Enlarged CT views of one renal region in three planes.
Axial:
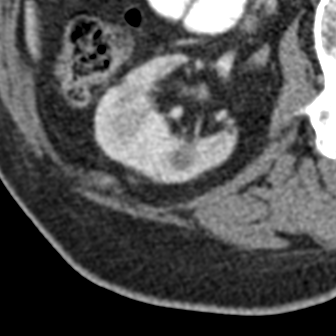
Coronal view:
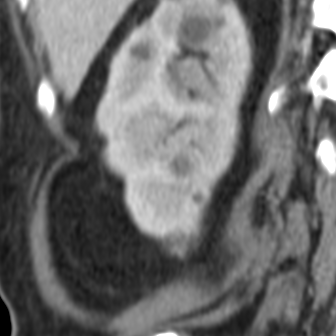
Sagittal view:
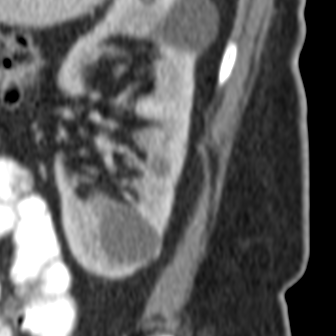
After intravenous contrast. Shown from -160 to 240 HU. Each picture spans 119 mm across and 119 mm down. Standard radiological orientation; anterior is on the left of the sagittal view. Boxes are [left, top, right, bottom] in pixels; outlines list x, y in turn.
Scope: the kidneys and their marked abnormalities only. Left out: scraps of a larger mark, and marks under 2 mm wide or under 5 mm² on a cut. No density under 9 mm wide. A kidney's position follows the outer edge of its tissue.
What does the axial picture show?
Right kidney tissue: outline [167, 54, 181, 54, 184, 56, 183, 59, 186, 63, 182, 64, 158, 81, 158, 90, 152, 96, 151, 108, 164, 116, 164, 123, 168, 126, 170, 135, 173, 136, 176, 141, 188, 144, 199, 142, 202, 138, 213, 136, 216, 132, 224, 130, 231, 130, 237, 138, 232, 149, 232, 153, 228, 155, 225, 161, 218, 163, 217, 166, 211, 168, 209, 172, 199, 174, 197, 178, 188, 180, 186, 183, 149, 183, 152, 180, 144, 174, 140, 174, 136, 172, 134, 168, 124, 166, 123, 163, 114, 161, 111, 157, 108, 157, 96, 141, 96, 110, 99, 108, 101, 99, 107, 95, 107, 91, 120, 85, 142, 64, 151, 62, 153, 58, 165, 56].
8 x 6 mm focal abnormality of the right kidney, posteromedial part, at [169, 145, 194, 170].
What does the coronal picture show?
Right kidney tissue: outline [159, 0, 219, 0, 224, 4, 230, 0, 236, 0, 237, 8, 247, 33, 250, 48, 249, 72, 238, 111, 238, 135, 229, 163, 207, 199, 202, 196, 195, 196, 192, 198, 195, 203, 204, 205, 202, 223, 198, 231, 195, 246, 192, 250, 174, 249, 170, 244, 163, 246, 151, 239, 136, 224, 134, 215, 127, 201, 123, 178, 111, 168, 101, 126, 100, 112, 112, 63, 130, 34, 151, 15, 157, 7].
- Focal abnormality of the right kidney, lateral upper pole, 6 x 6 mm, at [131, 42, 152, 62].
- The right kidney has a focal abnormality of 8 x 7 mm, at [170, 152, 193, 179].
- Focal abnormality of the right kidney, at [178, 14, 221, 52]; only its edge is cut here.
- Right renal focal abnormality, at [189, 193, 206, 206]; under 5 mm on this cut.
- Right renal focal abnormality, at [216, 0, 233, 6]; cut off by the picture's edge.
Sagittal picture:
Right kidney tissue: in two parts, outline [62, 161, 68, 182, 78, 199, 84, 201, 113, 200, 118, 205, 103, 225, 102, 239, 105, 251, 111, 262, 139, 263, 142, 265, 125, 280, 102, 279, 70, 249, 64, 224, 62, 198, 59, 194, 56, 179, 56, 166] and outline [115, 0, 141, 0, 147, 5, 151, 5, 156, 0, 176, 0, 168, 14, 157, 25, 154, 36, 171, 44, 178, 50, 197, 53, 199, 58, 195, 65, 195, 93, 191, 109, 191, 122, 189, 126, 189, 139, 185, 161, 174, 189, 174, 198, 170, 217, 162, 246, 158, 252, 155, 250, 154, 233, 134, 206, 138, 197, 138, 187, 142, 170, 143, 113, 155, 86, 156, 77, 161, 63, 160, 51, 149, 43, 145, 43, 139, 39, 108, 40, 106, 44, 98, 50, 95, 56, 86, 62, 85, 84, 83, 89, 76, 94, 70, 94, 61, 88, 60, 79, 62, 70, 74, 45, 82, 35, 88, 34, 96, 27].
- 22 x 19 mm focal abnormality of the right kidney, lower pole, at [100, 202, 157, 265].
- Focal abnormality of the right kidney, at [139, 0, 158, 7]; partly outside the picture.
- Focal abnormality of the right kidney, 8 x 6 mm, at [147, 152, 169, 179].
- Right renal focal abnormality, at [151, 0, 221, 55]; partly outside the picture.
The focal abnormality at [169, 145, 194, 170] (axial), [170, 152, 193, 179] (coronal) and [147, 152, 169, 179] (sagittal) is one and the same: right kidney, posteromedial part, at the junction of the lower pole and interpolar region, transverse 7 mm, AP 7 mm, craniocaudal 8 mm.